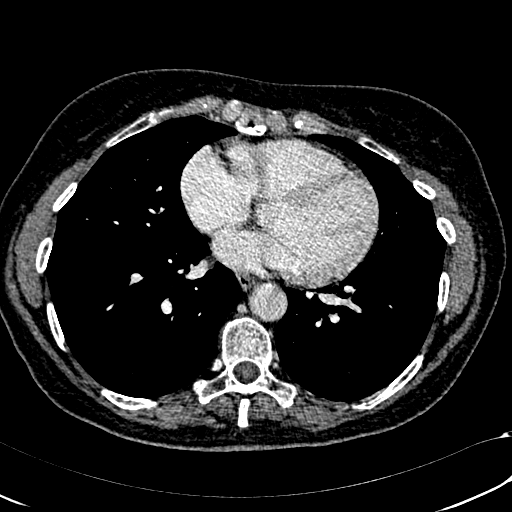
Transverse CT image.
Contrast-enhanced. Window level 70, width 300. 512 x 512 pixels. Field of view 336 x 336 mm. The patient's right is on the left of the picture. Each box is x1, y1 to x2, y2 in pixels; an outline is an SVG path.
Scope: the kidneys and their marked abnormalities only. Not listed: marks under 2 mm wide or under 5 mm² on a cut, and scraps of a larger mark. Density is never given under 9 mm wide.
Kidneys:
The slice lies above the level of the kidneys, by roughly 9 cm; no kidney tissue is cut.